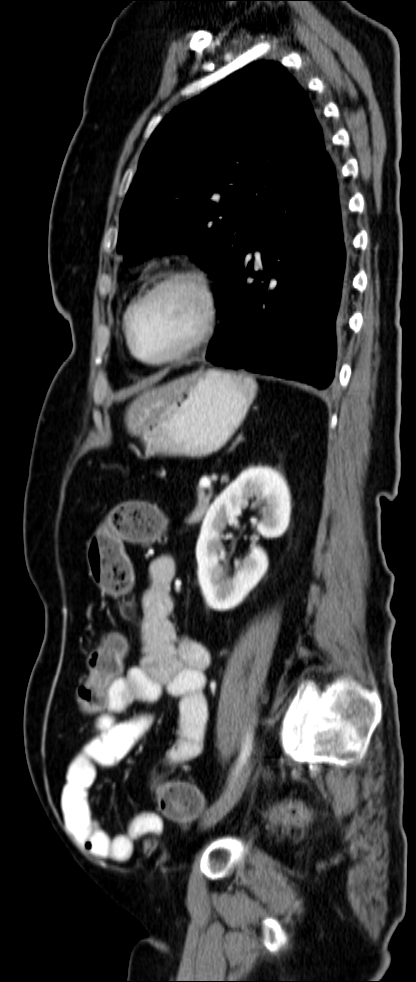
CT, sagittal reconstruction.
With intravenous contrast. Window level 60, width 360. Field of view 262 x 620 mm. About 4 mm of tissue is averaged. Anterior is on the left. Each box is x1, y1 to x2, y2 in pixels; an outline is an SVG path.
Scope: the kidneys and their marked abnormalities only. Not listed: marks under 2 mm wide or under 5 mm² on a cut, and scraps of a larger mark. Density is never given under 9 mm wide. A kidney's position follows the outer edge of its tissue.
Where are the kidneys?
Left kidney tissue: outline M253 467L269 468L283 477L290 496L291 510L289 524L280 537H264L261 533L259 525L260 520L263 517L264 505L261 504V500L259 498H253L249 501L248 506H245L234 513V519L227 524L224 530L221 532L219 538L222 543L221 546L223 549L229 552L234 550L229 561L231 572L236 573L240 570L242 558L248 554L250 550V545H255L265 552L267 566L266 571L239 604H237L227 611H216L207 603L202 592V586L199 581L198 572L199 567L196 559V546L201 532L202 524L212 504L223 493L224 490L229 487L239 476L246 470Z.
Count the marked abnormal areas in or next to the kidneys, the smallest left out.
None.
No focal abnormality is marked in the left kidney on this image.